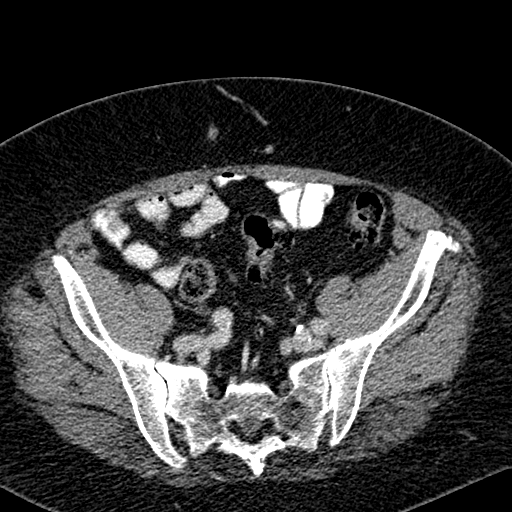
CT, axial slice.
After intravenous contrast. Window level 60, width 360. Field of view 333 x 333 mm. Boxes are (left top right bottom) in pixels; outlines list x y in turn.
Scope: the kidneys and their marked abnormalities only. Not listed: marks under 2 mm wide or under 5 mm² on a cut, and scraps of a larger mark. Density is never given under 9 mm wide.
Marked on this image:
The slice lies below the level of the kidneys, by about 8 cm; no kidney tissue is cut.